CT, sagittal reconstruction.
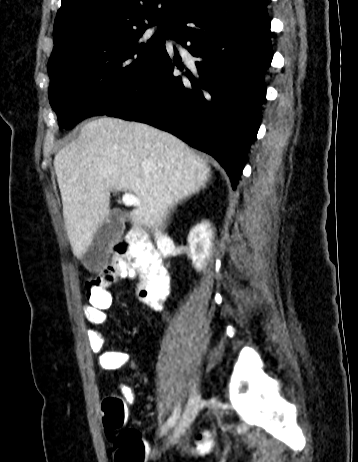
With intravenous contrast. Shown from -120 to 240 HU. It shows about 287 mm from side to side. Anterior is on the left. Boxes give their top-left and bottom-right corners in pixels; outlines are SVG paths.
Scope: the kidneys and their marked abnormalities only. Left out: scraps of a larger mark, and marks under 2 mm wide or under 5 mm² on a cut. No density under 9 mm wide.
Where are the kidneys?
Right kidney tissue: outline M203 221L209 222L213 227L214 242L210 252L209 261L204 269L197 270L195 269L193 265L190 246L187 240L190 231L196 225Z.
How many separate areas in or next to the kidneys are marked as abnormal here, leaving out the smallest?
None.
No focal abnormality is recorded in the right kidney on this cut.